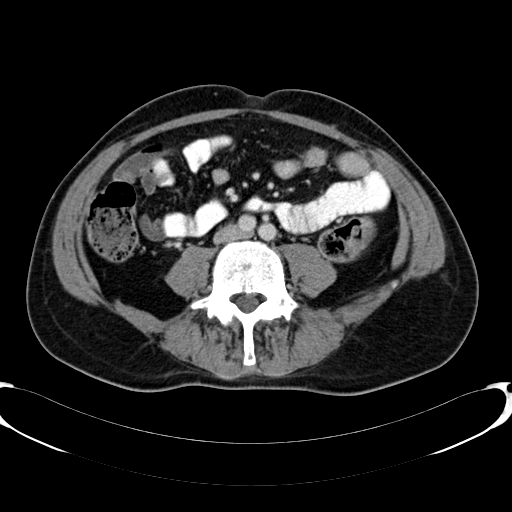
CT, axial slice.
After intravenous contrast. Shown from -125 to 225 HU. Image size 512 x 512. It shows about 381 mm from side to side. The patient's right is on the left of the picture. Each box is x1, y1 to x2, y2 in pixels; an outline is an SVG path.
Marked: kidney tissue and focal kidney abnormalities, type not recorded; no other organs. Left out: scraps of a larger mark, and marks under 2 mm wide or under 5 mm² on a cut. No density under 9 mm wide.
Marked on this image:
This slice is roughly 3 cm below the level of the kidneys and shows no kidney.